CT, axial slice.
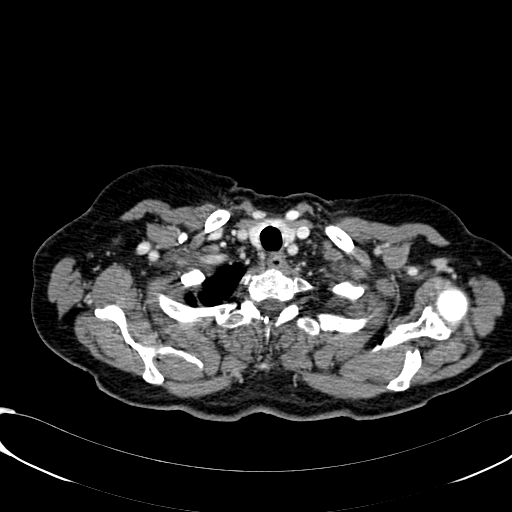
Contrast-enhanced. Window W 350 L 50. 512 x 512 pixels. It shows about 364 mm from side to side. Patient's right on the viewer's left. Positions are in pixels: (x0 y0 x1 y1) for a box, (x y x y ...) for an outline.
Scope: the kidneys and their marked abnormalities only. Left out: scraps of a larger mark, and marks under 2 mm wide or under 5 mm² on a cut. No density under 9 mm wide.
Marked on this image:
No kidney is on this slice, which lies about 27 cm above the level of the kidneys.